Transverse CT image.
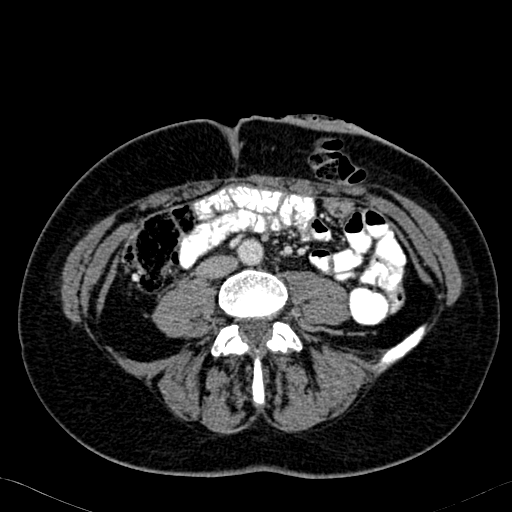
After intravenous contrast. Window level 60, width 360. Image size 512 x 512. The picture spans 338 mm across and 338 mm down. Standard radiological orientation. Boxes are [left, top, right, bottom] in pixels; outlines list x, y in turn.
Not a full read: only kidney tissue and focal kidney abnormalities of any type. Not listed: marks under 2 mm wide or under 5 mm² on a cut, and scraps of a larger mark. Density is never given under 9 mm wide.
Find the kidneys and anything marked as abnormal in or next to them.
No kidney is on this slice, which lies less than 3 cm below the level of the kidneys.